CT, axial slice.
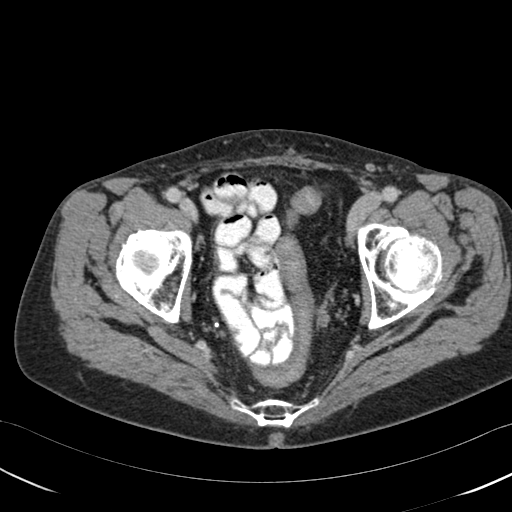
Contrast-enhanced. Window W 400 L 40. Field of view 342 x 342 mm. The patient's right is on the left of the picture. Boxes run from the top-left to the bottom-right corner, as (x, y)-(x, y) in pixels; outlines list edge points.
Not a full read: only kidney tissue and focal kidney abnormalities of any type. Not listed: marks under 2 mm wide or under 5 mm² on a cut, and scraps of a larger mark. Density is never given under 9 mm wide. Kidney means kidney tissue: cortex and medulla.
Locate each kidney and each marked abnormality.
This slice is about 12 cm below the level of the kidneys and shows no kidney.